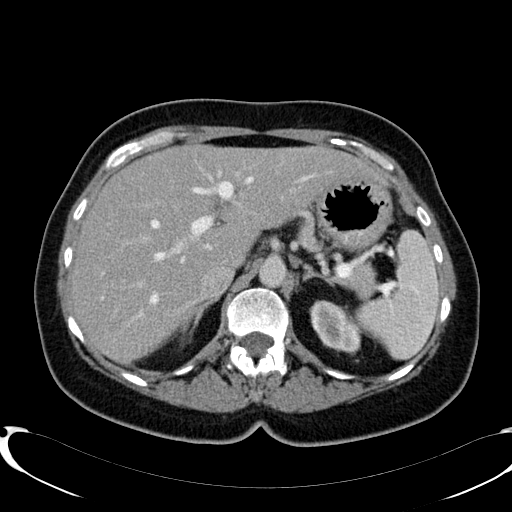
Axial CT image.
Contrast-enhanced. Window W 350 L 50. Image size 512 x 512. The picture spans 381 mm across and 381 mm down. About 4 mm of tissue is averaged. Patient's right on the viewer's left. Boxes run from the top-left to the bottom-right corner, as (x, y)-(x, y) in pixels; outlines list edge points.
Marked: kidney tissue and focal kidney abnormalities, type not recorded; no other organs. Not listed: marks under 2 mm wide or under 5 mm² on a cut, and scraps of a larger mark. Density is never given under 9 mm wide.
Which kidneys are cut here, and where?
This cut lies at the very end of the right kidney. Left kidney tissue: (308, 299)-(362, 355), at the level of its upper third.
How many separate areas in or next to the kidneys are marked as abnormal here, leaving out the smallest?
None.
No focal abnormality is marked in the left kidney on this image.